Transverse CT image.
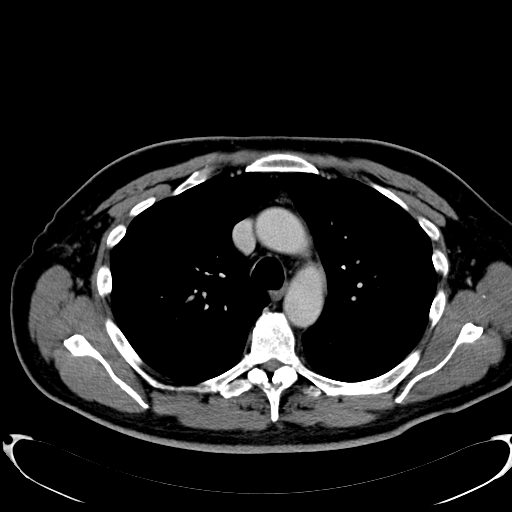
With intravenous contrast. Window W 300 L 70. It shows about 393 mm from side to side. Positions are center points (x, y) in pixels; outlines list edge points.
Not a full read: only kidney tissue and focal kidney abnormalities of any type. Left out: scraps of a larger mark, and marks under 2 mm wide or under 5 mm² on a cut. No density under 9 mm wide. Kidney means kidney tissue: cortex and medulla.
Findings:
The slice lies above the level of the kidneys, by roughly 21 cm; no kidney tissue is cut.